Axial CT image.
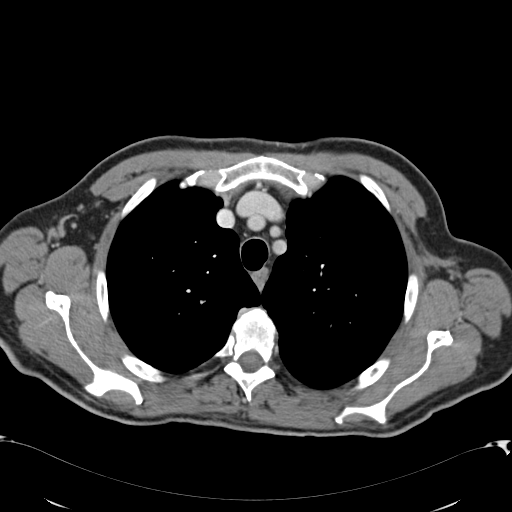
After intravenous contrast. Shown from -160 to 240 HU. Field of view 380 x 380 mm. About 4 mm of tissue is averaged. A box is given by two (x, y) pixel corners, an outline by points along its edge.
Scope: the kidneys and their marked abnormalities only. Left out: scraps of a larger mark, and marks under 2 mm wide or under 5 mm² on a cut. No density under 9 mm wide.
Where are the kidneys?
The slice lies above the level of the kidneys, by roughly 20 cm; no kidney tissue is cut.
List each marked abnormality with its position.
None.